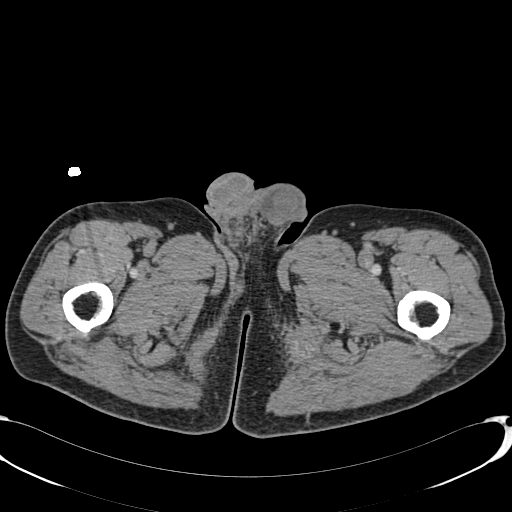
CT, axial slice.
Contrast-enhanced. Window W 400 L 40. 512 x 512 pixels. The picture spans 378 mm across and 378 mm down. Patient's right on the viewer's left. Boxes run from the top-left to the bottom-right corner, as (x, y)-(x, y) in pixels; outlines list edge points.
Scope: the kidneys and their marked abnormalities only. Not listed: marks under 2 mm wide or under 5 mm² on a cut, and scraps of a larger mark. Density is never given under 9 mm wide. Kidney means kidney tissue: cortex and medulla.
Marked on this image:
This slice is about 23 cm below the level of the kidneys and shows no kidney.